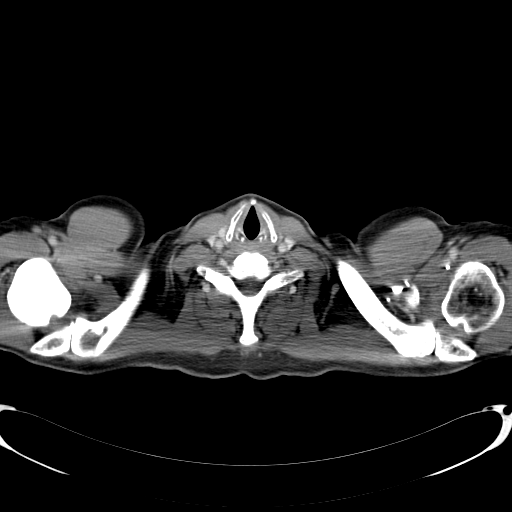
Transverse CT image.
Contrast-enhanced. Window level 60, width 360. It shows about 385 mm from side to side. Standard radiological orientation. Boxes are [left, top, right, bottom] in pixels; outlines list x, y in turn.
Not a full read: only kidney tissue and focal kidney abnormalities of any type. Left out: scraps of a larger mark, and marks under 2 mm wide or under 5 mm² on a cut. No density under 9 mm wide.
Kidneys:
This slice is roughly 33 cm above the level of the kidneys and shows no kidney.